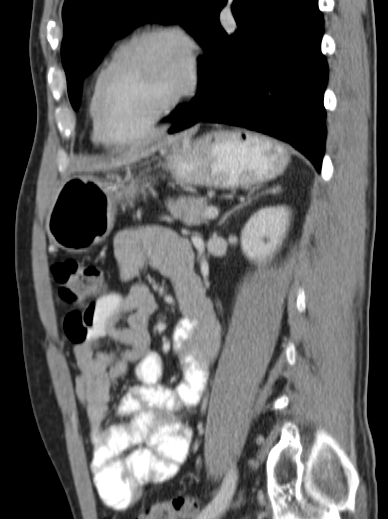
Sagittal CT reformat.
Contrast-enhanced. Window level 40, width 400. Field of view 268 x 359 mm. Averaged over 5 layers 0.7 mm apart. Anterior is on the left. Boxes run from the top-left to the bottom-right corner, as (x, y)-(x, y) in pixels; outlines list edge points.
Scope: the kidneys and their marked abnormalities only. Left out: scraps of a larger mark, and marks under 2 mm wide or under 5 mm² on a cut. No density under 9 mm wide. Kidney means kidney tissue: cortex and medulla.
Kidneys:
Left kidney tissue: outline (281, 206) (288, 211) (290, 217) (284, 229) (285, 236) (282, 238) (285, 240) (280, 251) (275, 253) (265, 262) (257, 263) (244, 253) (241, 236) (242, 231) (252, 217) (261, 209) (277, 208).
Left renal focal abnormality, at (263, 238)-(268, 244); smaller than 5 mm in this plane.